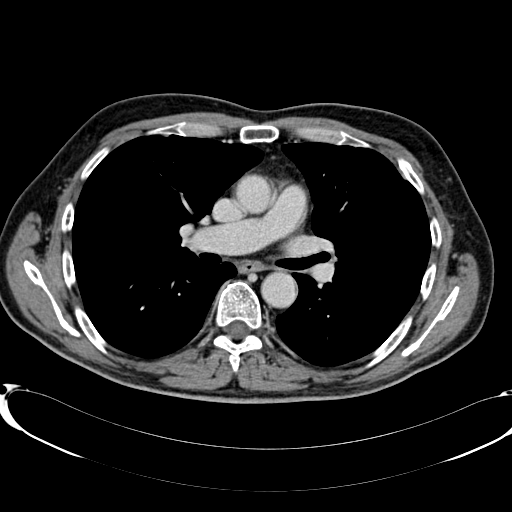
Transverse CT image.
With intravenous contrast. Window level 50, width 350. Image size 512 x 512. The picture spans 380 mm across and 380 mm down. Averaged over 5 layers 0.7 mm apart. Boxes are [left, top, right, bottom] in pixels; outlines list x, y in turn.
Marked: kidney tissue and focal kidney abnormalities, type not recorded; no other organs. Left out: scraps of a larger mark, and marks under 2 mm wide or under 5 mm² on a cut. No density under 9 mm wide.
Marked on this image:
The slice lies above the level of the kidney, by roughly 19 cm; no kidney tissue is cut.